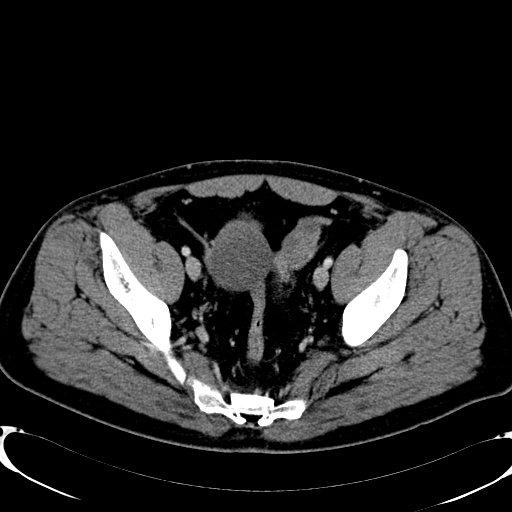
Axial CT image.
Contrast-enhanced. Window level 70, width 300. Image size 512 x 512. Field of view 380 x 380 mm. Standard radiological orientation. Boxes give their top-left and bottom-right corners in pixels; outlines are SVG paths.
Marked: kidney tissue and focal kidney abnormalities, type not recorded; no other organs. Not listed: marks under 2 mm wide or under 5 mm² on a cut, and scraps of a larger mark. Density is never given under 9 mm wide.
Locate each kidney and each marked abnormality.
This slice is roughly 17 cm below the level of the kidneys and shows no kidney.